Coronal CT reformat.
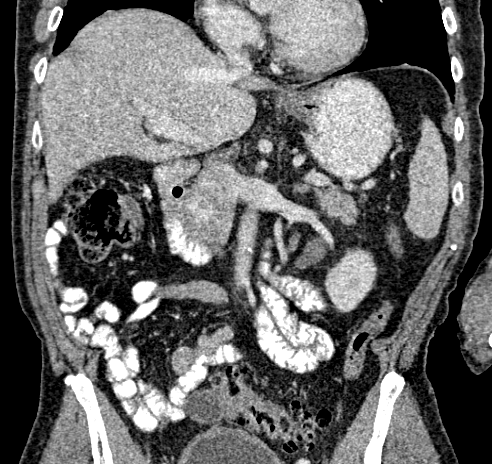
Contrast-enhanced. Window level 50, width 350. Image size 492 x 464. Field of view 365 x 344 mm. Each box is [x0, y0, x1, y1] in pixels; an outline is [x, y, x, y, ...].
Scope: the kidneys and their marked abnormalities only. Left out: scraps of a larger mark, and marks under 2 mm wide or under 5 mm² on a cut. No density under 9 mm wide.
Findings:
The right renal parenchyma is at [183, 191, 217, 226]; the outlined structure lies near the midline and may not be kidney. Left kidney tissue: [323, 248, 379, 314].
No focal lesion is recorded in either kidney on this cut.